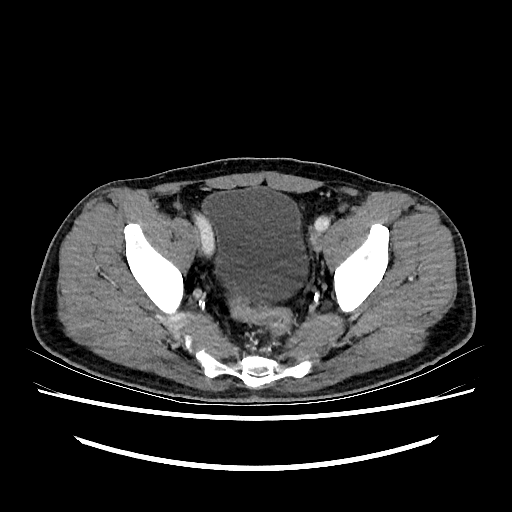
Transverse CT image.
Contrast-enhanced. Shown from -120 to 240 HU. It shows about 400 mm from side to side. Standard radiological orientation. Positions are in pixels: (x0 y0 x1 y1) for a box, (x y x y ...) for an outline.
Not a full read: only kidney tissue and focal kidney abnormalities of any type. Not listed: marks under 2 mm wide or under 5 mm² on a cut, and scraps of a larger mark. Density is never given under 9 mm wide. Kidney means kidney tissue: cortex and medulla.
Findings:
This slice is roughly 12 cm below the level of the kidneys and shows no kidney.